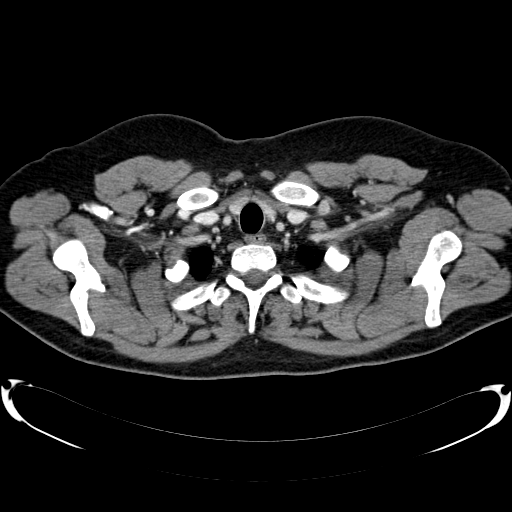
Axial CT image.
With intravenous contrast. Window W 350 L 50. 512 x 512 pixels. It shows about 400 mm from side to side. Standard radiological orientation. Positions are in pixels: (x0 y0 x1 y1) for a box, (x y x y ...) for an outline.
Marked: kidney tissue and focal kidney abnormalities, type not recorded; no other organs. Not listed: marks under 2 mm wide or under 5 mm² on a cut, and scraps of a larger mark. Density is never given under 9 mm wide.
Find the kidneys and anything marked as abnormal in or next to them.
The slice lies above the level of the kidneys, by roughly 27 cm; no kidney tissue is cut.